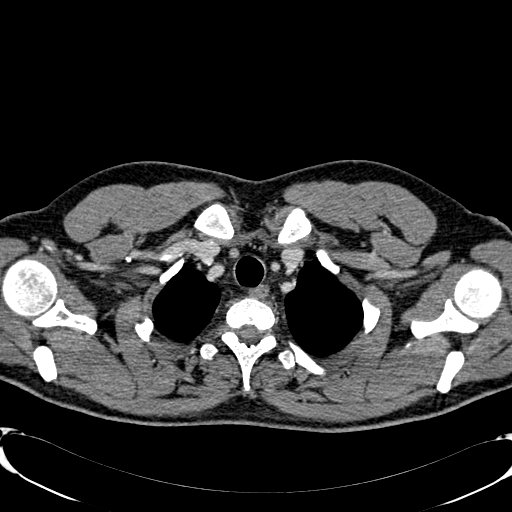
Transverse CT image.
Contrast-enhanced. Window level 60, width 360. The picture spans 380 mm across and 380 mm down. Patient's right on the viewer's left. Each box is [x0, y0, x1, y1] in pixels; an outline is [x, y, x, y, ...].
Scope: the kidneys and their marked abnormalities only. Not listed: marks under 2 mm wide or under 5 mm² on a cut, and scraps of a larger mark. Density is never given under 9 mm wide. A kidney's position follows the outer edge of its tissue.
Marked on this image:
The slice lies above the level of the kidneys, by about 23 cm; no kidney tissue is cut.